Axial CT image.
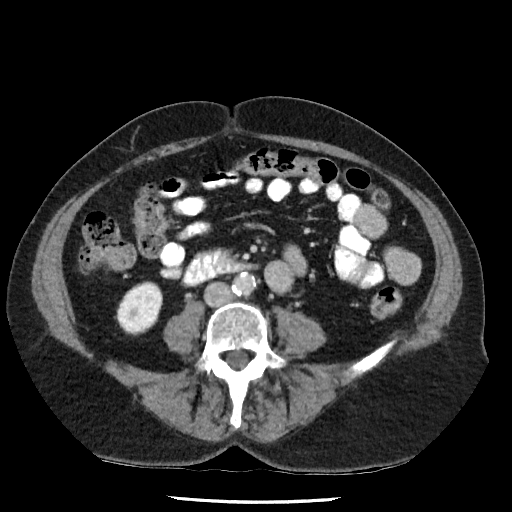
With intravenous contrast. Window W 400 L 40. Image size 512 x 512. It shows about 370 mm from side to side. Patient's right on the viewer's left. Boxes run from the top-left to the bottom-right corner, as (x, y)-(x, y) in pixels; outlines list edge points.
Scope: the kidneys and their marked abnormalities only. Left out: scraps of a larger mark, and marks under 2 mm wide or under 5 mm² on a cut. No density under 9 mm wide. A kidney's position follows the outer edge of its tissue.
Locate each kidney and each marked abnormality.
Right kidney (116, 283)-(163, 335), cut through its lower third. The left kidney is not seen on this cut.
The right kidney shows no marked lesion here.